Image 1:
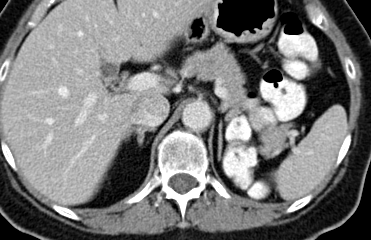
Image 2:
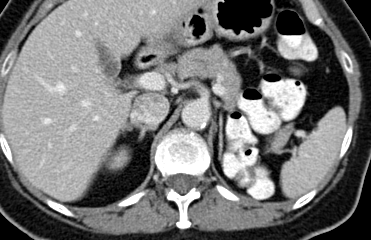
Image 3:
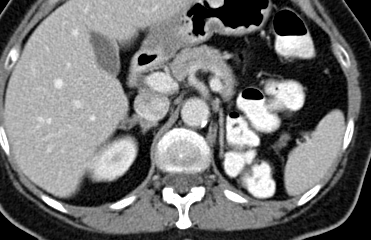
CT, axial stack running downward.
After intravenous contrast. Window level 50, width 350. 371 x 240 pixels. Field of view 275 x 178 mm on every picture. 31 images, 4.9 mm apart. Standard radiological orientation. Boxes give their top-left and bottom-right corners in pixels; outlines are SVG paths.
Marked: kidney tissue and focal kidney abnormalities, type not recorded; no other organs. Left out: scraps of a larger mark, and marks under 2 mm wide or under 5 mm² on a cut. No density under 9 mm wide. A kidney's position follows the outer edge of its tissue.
Right kidney: first seen on image 2. On image 2, right kidney x1=108 y1=149 x2=130 y2=169. No lesion is marked on images 1 to 3.
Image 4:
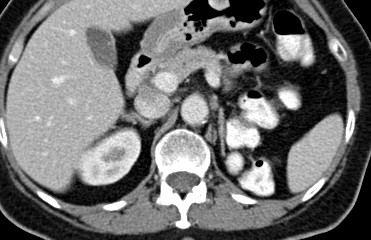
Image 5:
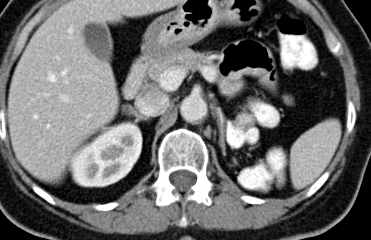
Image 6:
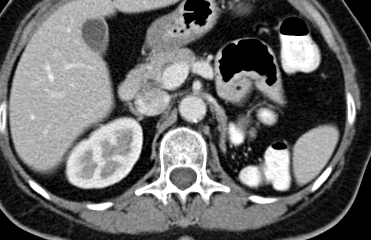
On image 4, right kidney x1=77 y1=125 x2=143 y2=188. Images 4 to 6: no lesion recorded.
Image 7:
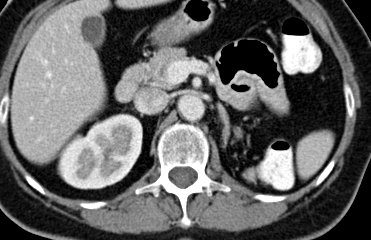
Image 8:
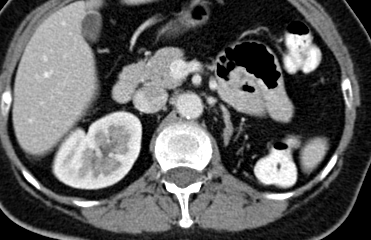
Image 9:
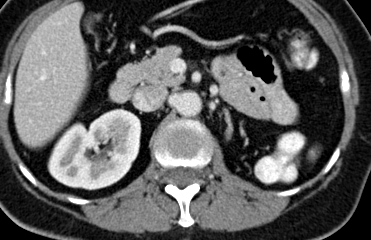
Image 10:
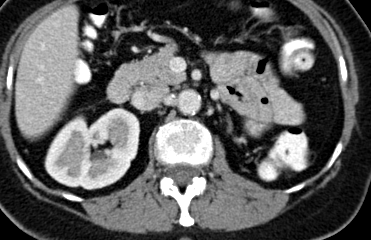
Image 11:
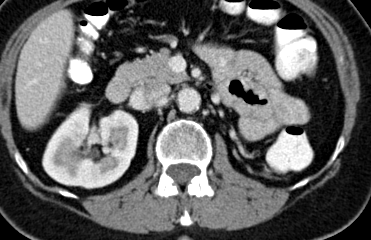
On image 7, right kidney x1=57 y1=112 x2=145 y2=192. Images 7 to 11: no lesion recorded.
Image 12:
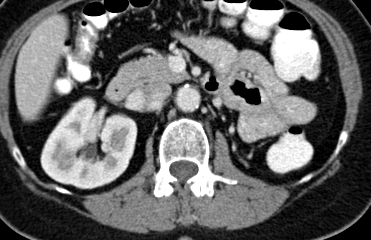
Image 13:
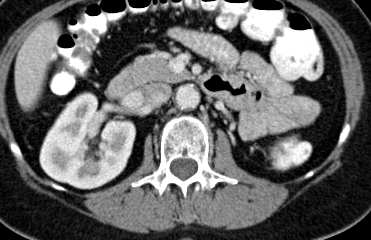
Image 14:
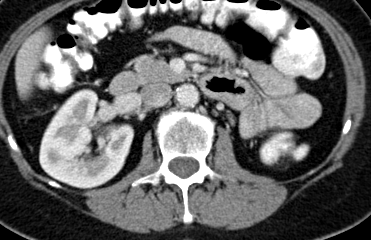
On image 12, right kidney x1=39 y1=96 x2=139 y2=191. Images 12 to 14: no lesion recorded.
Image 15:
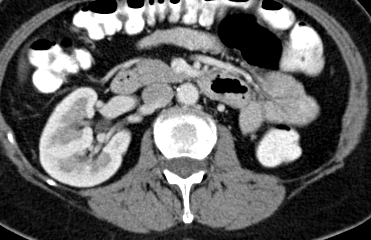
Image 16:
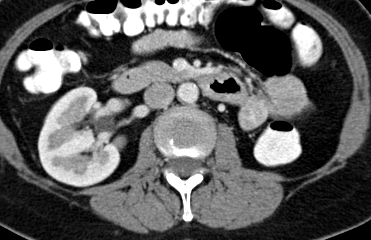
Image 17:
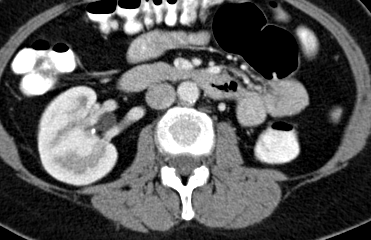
On image 15, right kidney x1=37 y1=86 x2=132 y2=189. Images 15 to 17: no lesion recorded.
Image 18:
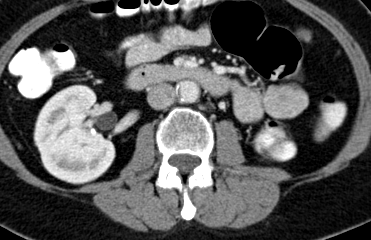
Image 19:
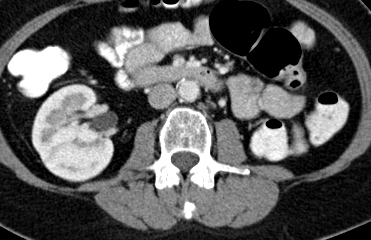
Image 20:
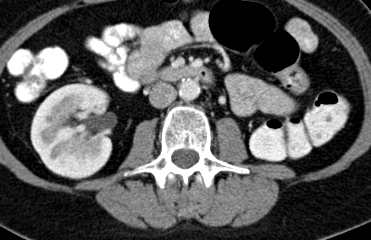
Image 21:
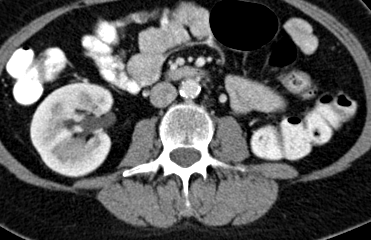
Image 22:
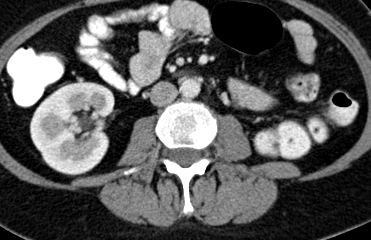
On image 19, right kidney x1=30 y1=82 x2=116 y2=183. No lesion is marked on images 18 to 22.
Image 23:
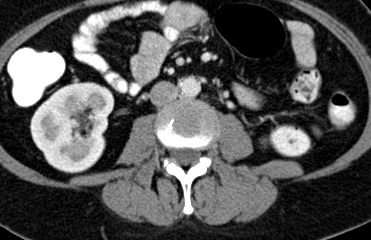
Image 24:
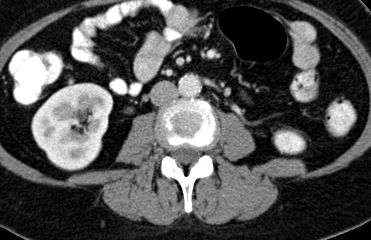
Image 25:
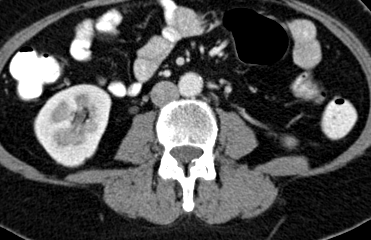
On image 24, right kidney x1=30 y1=81 x2=115 y2=174. Images 23 to 25: no lesion recorded.
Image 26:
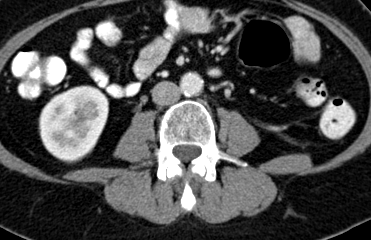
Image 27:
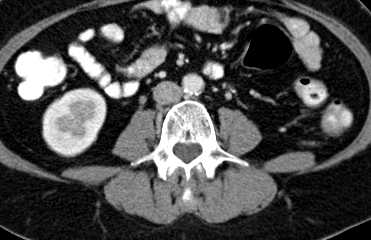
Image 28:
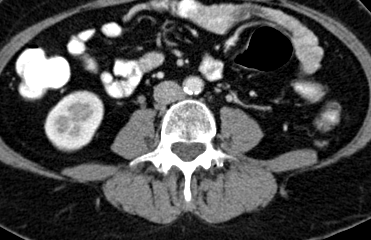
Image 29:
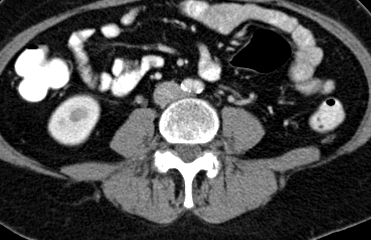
Image 28: right kidney x1=42 y1=89 x2=105 y2=153. No lesion is marked on images 26 to 29.
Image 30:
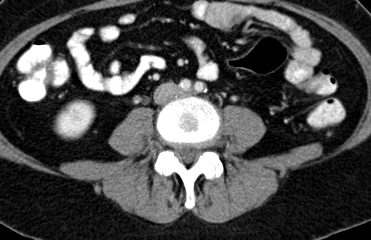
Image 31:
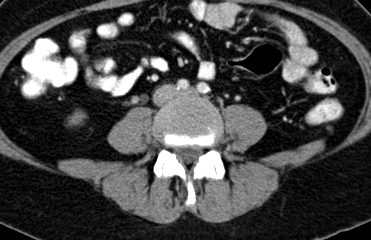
Images 30 to 31: no lesion recorded. Right kidney: last seen on image 30.
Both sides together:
Right kidney: about 15 cm long, about 330 mL of kidney tissue, no marked lesions.
There is no left kidney.